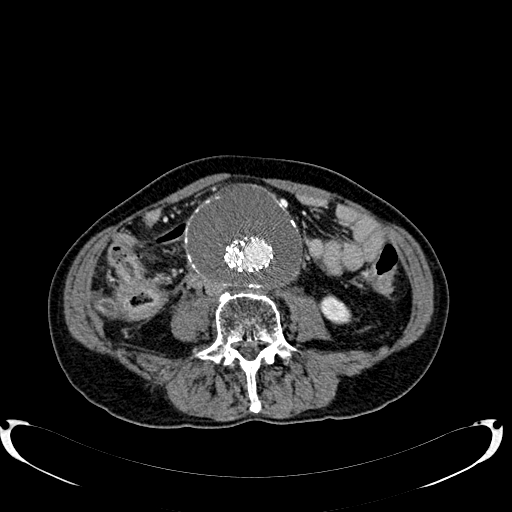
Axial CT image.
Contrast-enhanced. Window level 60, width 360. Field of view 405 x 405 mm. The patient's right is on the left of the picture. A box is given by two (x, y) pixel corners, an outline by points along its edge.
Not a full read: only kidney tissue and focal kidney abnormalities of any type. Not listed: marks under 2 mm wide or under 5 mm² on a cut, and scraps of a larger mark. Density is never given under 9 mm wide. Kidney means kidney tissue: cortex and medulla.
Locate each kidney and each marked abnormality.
No right kidney on this image. Left kidney (319, 293)-(353, 326); the slice crosses its lower pole.